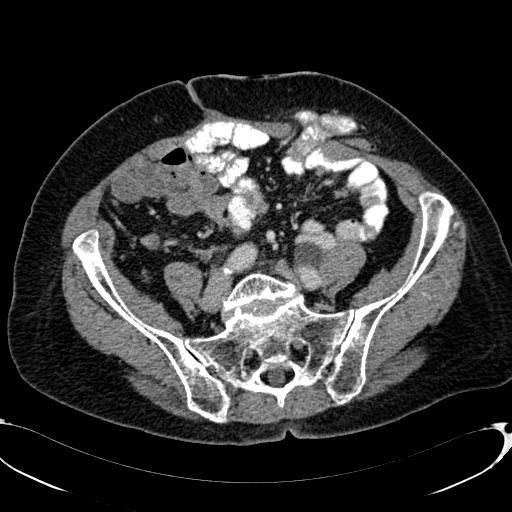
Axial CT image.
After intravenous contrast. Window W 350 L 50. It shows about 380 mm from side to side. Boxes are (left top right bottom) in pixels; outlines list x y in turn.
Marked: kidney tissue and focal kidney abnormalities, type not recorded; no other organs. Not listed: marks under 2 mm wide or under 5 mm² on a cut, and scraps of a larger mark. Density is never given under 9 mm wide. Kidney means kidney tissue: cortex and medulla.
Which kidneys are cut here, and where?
The slice lies below the level of the kidneys, by roughly 3 cm; no kidney tissue is cut.
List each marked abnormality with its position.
None.